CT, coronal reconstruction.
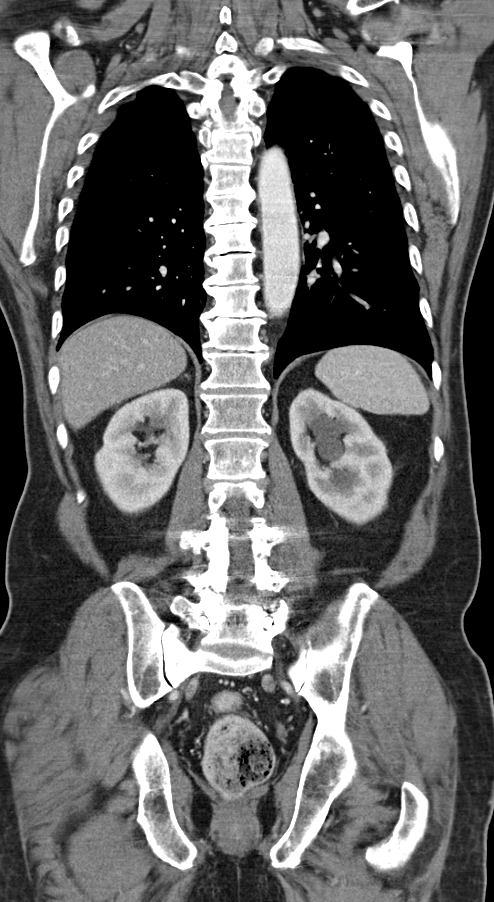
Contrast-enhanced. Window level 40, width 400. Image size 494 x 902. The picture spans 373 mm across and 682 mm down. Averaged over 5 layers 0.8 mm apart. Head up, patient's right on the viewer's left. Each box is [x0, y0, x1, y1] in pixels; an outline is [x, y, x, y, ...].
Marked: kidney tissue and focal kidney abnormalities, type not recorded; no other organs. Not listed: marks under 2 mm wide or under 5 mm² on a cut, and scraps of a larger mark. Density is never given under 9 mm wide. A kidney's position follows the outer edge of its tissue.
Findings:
Right kidney tissue: outline [165, 389, 180, 390, 186, 395, 188, 399, 188, 451, 185, 459, 180, 465, 173, 479, 170, 488, 157, 503, 142, 510, 139, 513, 125, 513, 117, 508, 112, 499, 103, 489, 99, 475, 96, 471, 95, 456, 101, 449, 103, 442, 103, 434, 117, 410, 147, 393]. Left kidney tissue: outline [306, 389, 314, 389, 336, 401, 342, 402, 354, 408, 366, 420, 385, 447, 386, 454, 392, 467, 392, 484, 389, 489, 387, 503, 385, 508, 378, 516, 365, 524, 359, 525, 350, 522, 327, 507, 311, 491, 307, 483, 305, 466, 297, 456, 292, 443, 290, 435, 289, 416, 290, 407, 294, 399, 303, 390].
No focal abnormality is marked in the right kidney on this image.